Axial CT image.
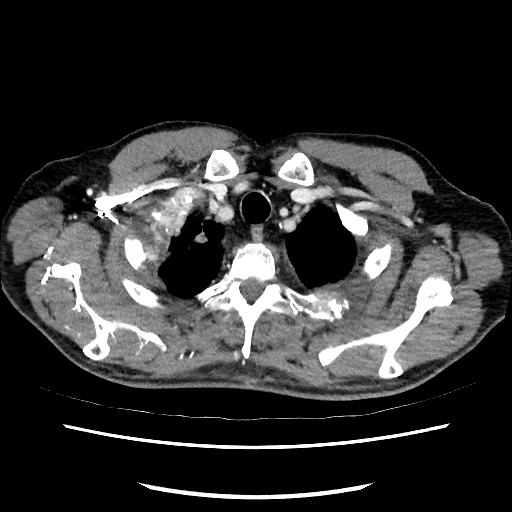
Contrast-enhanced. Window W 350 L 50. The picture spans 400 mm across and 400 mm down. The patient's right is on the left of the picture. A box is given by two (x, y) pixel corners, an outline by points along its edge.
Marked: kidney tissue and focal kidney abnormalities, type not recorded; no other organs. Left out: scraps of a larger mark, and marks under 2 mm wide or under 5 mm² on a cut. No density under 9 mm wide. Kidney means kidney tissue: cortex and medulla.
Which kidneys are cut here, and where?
This slice is roughly 22 cm above the level of the kidneys and shows no kidney.
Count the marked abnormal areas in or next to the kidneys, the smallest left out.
None.